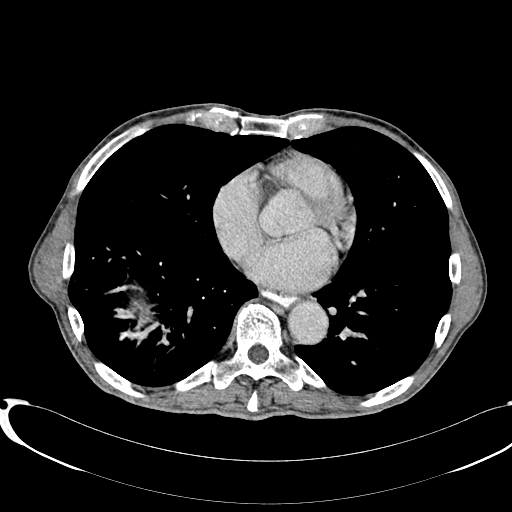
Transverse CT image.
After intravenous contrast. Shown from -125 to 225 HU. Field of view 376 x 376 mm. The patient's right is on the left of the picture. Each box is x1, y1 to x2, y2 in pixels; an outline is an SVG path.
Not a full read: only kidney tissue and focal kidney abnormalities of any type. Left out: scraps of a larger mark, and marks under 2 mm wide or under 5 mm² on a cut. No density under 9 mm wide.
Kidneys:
This slice is roughly 8 cm above the level of the kidneys and shows no kidney.